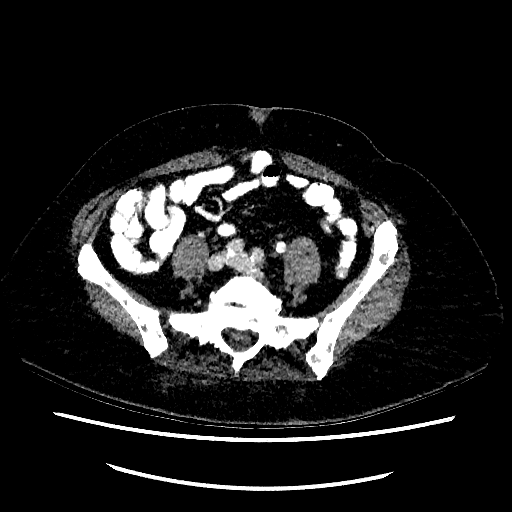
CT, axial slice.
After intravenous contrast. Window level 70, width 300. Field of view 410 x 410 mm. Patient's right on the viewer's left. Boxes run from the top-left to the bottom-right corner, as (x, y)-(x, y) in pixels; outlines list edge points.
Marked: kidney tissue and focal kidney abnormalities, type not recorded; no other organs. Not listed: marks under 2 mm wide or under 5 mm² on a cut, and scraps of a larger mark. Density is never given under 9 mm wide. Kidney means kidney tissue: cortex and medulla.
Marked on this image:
The slice lies below the level of the kidneys, by less than 3 cm; no kidney tissue is cut.